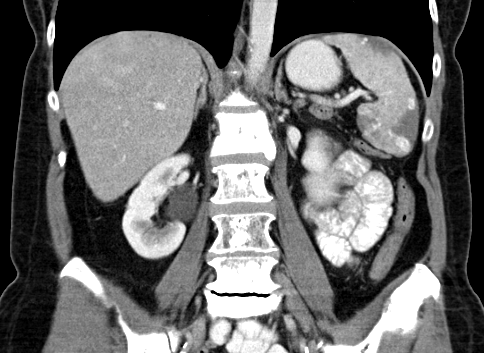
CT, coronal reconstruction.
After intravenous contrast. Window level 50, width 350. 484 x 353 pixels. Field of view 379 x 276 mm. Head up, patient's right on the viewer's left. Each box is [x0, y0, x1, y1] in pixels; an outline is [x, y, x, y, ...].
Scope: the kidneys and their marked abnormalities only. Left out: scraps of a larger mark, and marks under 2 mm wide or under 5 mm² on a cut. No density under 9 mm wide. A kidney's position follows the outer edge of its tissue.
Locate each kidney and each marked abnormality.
The right renal parenchyma is at [120, 153, 191, 260]. The left renal parenchyma is at [301, 134, 337, 207].
No focal abnormality is marked in either kidney on this image.